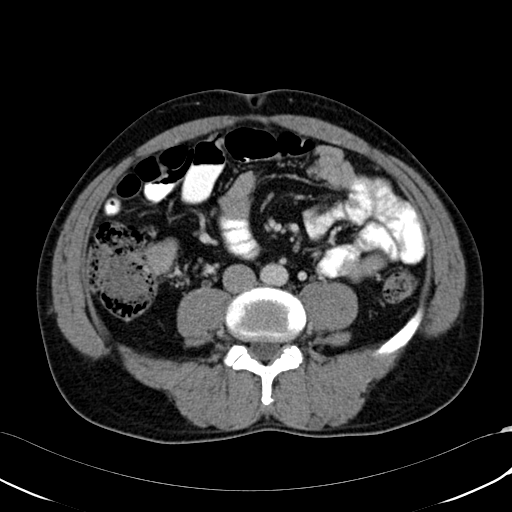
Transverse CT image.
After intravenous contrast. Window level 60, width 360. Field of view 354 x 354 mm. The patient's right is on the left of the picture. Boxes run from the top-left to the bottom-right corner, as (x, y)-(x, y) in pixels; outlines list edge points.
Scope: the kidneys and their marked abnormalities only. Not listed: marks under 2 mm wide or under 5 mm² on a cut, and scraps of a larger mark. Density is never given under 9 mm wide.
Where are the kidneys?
The slice lies below the level of the kidneys, by less than 3 cm; no kidney tissue is cut.
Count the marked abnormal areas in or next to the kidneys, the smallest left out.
None.